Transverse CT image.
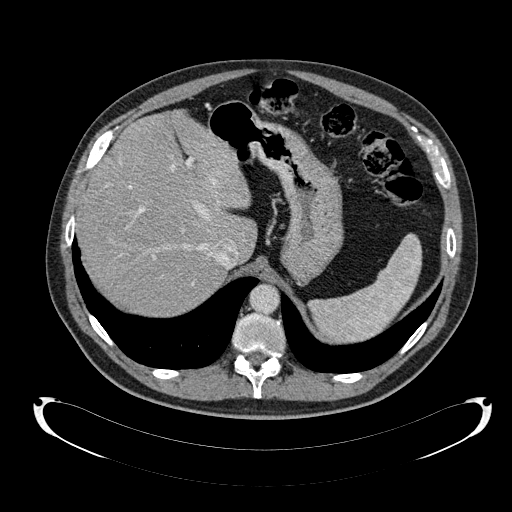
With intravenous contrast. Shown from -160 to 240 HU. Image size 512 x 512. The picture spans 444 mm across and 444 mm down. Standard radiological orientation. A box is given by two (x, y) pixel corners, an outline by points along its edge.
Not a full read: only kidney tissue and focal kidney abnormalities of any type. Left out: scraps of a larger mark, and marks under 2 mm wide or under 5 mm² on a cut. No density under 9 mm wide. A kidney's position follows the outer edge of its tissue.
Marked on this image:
No kidney is on this slice, which lies roughly 4 cm above the level of the kidneys.